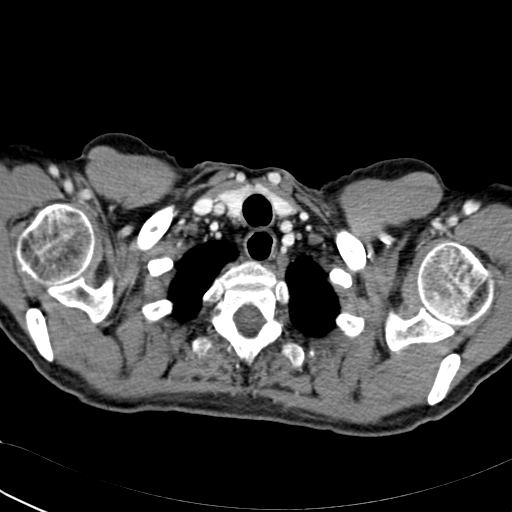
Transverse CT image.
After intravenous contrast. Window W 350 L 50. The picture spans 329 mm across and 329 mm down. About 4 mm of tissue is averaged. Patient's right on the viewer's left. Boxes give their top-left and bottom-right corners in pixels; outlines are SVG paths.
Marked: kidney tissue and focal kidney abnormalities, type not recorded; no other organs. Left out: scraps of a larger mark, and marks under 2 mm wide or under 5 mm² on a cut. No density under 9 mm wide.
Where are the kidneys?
This slice is roughly 27 cm above the level of the kidney and shows no kidney.
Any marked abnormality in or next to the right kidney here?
No.
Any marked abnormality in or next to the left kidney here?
No.